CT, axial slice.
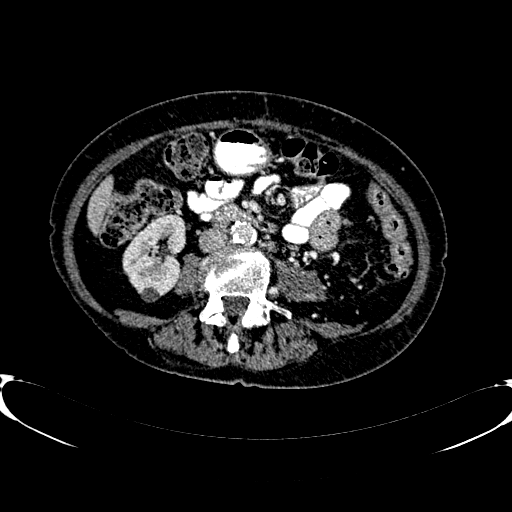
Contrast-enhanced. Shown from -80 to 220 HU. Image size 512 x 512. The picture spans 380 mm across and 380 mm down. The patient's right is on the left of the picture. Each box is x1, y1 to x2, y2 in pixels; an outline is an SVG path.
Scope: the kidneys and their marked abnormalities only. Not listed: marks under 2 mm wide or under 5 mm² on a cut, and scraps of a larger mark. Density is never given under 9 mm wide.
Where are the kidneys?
Right kidney tissue: outline M167 215H177L185 224V247L181 252L174 253L171 251L170 245L172 244L170 242H168V239L160 238L156 247H153L151 249L150 255H148L154 257L156 260H159L161 263H162L167 256H174L179 263V276L177 283L170 291L161 296L152 287L146 288L139 295L137 289L129 280V277L124 273V252L127 250L129 244L132 242L133 238L137 234L142 232L151 222Z. The left renal fossa holds no kidney.
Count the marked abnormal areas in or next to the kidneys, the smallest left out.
One.
15 x 11 mm focal abnormality of the right kidney, posterior part, at x1=139 y1=286 x2=161 y2=303; about 15 HU inside, close to water in density.